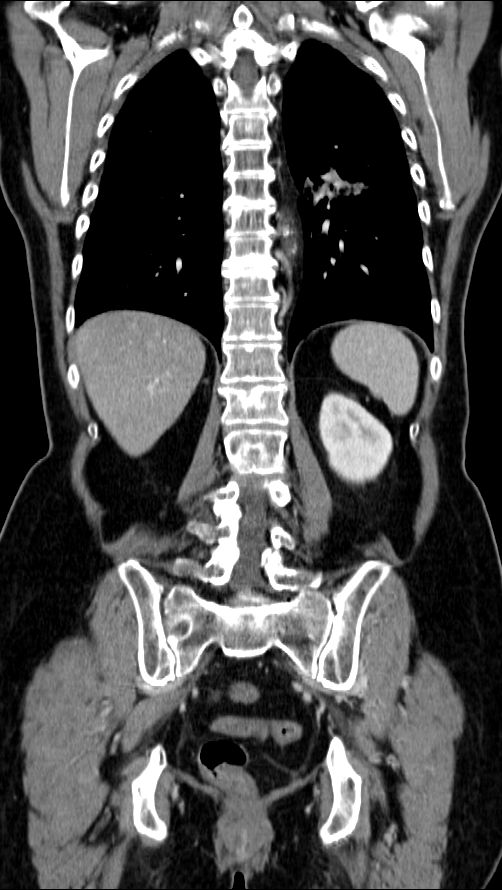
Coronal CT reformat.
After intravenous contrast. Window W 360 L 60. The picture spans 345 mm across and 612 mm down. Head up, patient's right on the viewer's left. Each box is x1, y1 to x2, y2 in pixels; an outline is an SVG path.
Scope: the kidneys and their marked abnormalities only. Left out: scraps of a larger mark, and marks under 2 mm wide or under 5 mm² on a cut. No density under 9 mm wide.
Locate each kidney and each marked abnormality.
No right kidney on this image. Left kidney tissue: x1=318 y1=391 x2=394 y2=485.